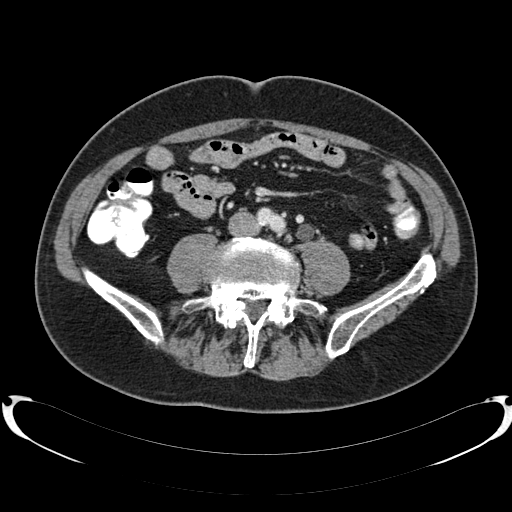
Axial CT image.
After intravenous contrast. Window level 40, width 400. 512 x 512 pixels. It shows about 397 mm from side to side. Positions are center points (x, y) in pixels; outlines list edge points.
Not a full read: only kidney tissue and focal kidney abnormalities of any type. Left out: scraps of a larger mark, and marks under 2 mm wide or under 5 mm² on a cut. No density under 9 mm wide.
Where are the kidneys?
No kidney is on this slice, which lies less than 3 cm below the level of the kidneys.
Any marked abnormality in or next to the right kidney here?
No.
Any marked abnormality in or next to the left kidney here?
No.